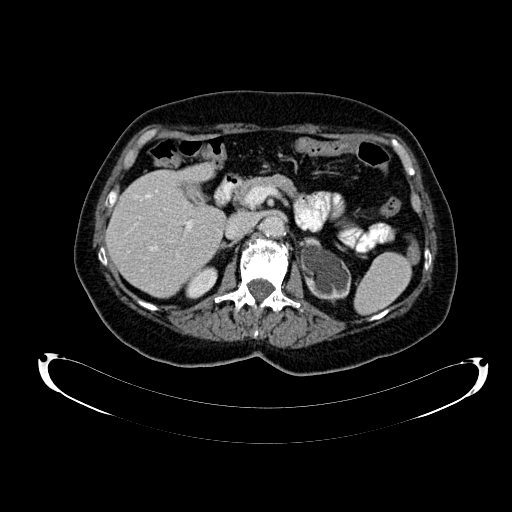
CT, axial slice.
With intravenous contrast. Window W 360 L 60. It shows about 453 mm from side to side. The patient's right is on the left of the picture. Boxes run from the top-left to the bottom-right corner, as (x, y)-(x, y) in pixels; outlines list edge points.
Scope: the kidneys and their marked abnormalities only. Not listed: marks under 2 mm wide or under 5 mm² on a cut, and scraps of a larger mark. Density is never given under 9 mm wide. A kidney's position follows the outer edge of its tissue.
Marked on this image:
Right kidney tissue: outline (207, 268) (214, 268) (217, 271) (217, 279) (215, 284) (212, 286) (208, 292) (197, 298) (191, 298) (186, 295) (186, 287) (188, 286) (190, 281) (198, 275) (201, 271); the slice crosses its upper pole. Left kidney tissue: outline (341, 262) (348, 268) (351, 275) (351, 286) (349, 293) (345, 297) (338, 300) (326, 300) (315, 296) (307, 287) (304, 276) (307, 275) (323, 290) (326, 291) (340, 290) (345, 285) (347, 281) (346, 271), at the level of its interpolar region.
No focal abnormality is marked in either kidney on this image.